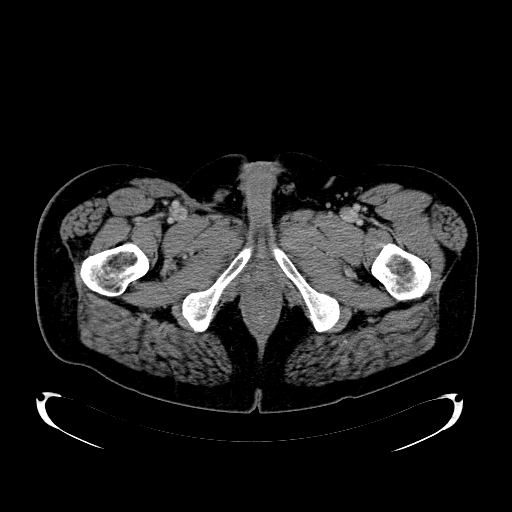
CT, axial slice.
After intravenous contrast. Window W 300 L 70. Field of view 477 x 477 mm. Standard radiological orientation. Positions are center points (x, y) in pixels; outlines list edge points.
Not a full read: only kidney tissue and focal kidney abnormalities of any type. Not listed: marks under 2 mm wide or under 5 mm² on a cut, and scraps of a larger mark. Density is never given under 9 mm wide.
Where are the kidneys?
No kidney is on this slice, which lies roughly 25 cm below the level of the kidneys.
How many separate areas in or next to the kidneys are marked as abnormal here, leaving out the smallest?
None.